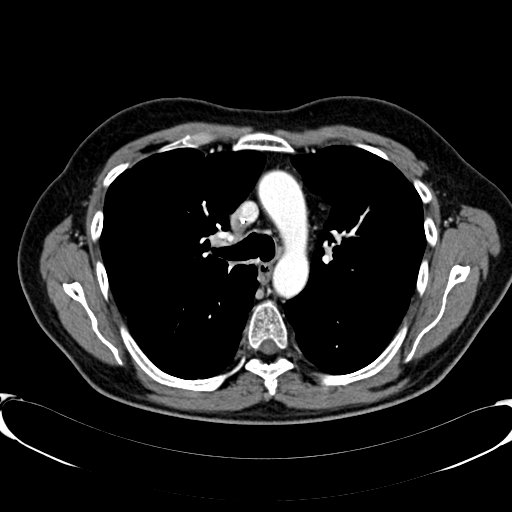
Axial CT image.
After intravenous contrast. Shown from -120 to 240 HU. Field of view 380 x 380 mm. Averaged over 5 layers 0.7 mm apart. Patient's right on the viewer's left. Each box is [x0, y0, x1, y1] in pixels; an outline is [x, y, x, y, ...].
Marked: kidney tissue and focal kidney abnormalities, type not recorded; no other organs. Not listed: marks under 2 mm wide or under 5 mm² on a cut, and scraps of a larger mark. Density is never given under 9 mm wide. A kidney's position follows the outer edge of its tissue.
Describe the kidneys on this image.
The slice lies above the level of the kidneys, by about 21 cm; no kidney tissue is cut.